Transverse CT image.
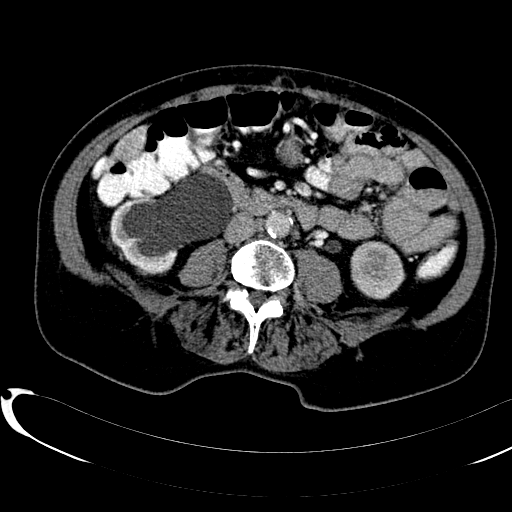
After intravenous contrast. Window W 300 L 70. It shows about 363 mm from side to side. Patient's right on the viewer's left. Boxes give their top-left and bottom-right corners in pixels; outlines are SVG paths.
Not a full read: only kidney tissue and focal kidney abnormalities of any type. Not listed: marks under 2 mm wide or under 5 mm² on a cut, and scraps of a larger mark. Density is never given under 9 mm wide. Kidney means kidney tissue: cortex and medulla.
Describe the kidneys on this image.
Right kidney tissue: x1=109 y1=197 x2=177 y2=276. The left renal parenchyma is at x1=348 y1=239 x2=407 y2=302, at the level of its lower pole.
| Finding | Site and notes | Size | Density | Location |
|---|---|---|---|---|
| focal abnormality, right kidney | posterior part | 9 mm | - | x1=134 y1=267 x2=147 y2=277 |
No focal abnormality is recorded in the left kidney on this cut.